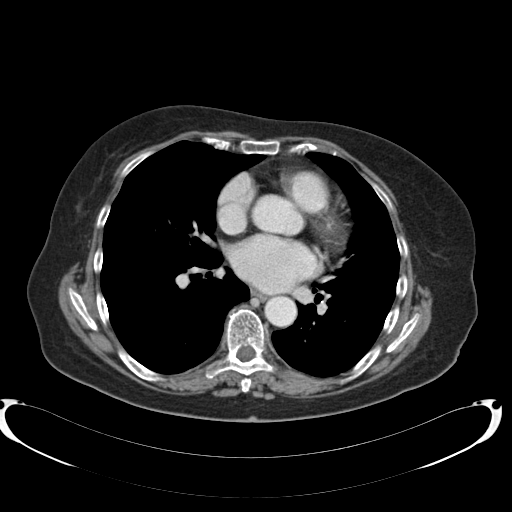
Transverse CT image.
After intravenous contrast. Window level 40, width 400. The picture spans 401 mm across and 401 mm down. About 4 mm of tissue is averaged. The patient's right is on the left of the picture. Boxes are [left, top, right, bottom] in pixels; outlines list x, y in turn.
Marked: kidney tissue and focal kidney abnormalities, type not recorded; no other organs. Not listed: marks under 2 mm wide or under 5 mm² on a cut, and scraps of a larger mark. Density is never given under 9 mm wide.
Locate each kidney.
This slice is roughly 10 cm above the level of the kidneys and shows no kidney.
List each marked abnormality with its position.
None.